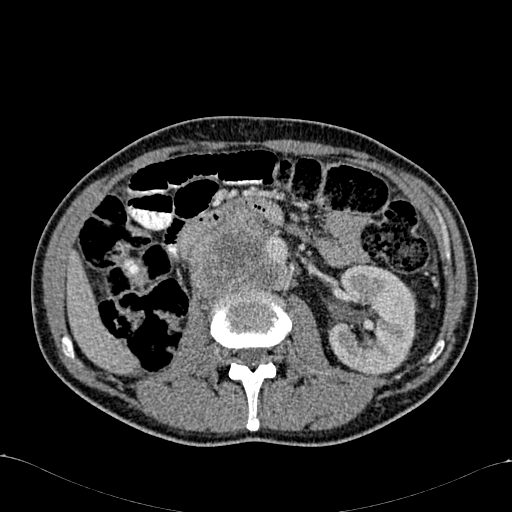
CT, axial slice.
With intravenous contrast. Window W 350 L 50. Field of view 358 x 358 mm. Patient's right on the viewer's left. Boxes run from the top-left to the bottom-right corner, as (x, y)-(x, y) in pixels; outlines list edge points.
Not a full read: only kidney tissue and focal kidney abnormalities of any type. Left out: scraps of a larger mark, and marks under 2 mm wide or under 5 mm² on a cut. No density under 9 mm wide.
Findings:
There is no right kidney. Left kidney tissue: (327, 264)-(418, 377), cut through its middle third.
The left kidney shows no marked abnormality here.